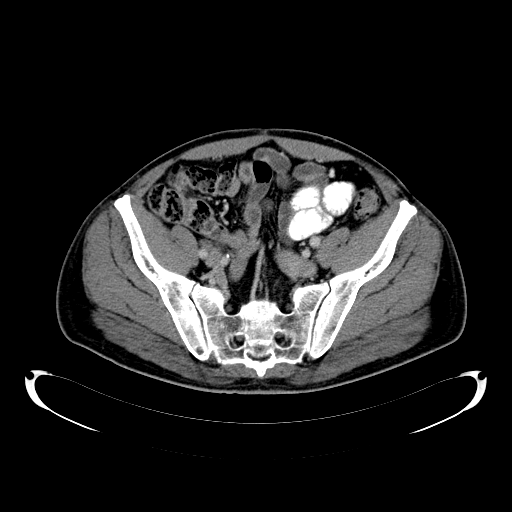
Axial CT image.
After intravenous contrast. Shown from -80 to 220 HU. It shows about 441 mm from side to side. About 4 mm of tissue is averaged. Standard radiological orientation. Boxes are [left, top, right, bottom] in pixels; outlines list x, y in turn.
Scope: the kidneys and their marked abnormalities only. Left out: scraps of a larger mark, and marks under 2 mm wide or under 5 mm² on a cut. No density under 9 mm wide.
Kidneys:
This slice is about 8 cm below the level of the kidneys and shows no kidney.